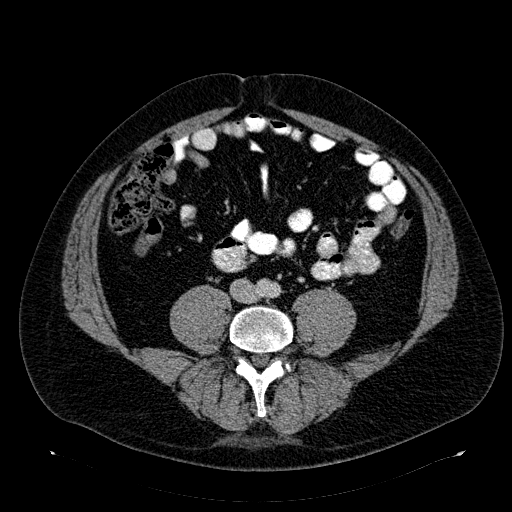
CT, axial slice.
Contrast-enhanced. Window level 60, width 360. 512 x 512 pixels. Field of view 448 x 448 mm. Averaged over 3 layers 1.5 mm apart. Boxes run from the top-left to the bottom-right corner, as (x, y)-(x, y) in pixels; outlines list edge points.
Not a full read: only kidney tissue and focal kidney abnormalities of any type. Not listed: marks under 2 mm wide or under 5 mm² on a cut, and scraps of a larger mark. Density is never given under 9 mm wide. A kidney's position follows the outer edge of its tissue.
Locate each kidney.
The slice lies below the level of the kidneys, by about 4 cm; no kidney tissue is cut.
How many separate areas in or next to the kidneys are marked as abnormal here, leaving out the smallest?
None.